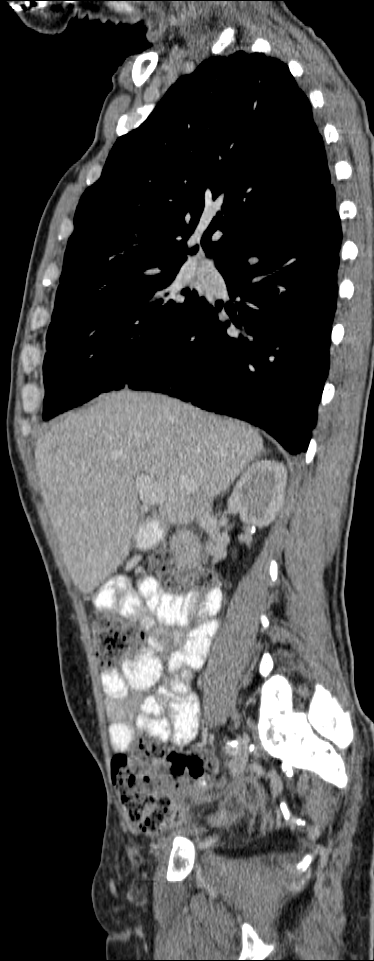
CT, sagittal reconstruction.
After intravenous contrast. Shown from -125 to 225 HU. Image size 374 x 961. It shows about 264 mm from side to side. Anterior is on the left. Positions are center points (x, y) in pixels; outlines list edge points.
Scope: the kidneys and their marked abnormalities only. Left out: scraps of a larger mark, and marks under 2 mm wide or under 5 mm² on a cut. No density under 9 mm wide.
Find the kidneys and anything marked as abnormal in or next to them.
Right kidney tissue: outline (262, 460) (279, 460) (284, 465) (284, 468) (287, 473) (287, 490) (283, 500) (282, 509) (271, 524) (268, 526) (249, 526) (249, 524) (247, 522) (244, 522) (239, 517) (238, 514) (226, 513) (226, 508) (230, 502) (230, 497) (233, 495) (233, 490) (235, 486) (245, 471) (251, 465) (254, 465).
The right kidney shows no marked lesion here.